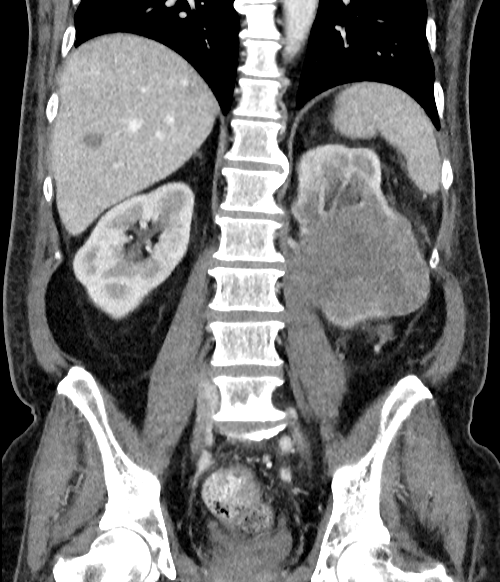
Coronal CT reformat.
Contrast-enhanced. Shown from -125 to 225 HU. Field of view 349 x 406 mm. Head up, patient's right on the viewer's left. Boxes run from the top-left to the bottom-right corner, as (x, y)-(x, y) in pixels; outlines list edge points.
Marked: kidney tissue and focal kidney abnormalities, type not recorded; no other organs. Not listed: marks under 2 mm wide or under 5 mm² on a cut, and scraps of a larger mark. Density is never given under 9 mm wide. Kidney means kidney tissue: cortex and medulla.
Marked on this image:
Right kidney tissue: outline (175, 182) (184, 182) (189, 186) (194, 194) (195, 199) (194, 213) (191, 225) (191, 236) (185, 255) (169, 277) (129, 315) (123, 319) (113, 318) (91, 299) (86, 288) (77, 279) (73, 267) (73, 261) (76, 254) (85, 244) (99, 221) (115, 206) (138, 195) (150, 193) (168, 183). Left kidney tissue: outline (327, 143) (339, 143) (348, 148) (369, 148) (376, 152) (381, 164) (381, 188) (391, 206) (393, 214) (387, 214) (384, 212) (382, 208) (376, 206) (340, 205) (332, 209) (329, 209) (327, 210) (331, 213) (330, 215) (316, 216) (309, 219) (300, 220) (298, 222) (295, 221) (292, 215) (292, 204) (299, 189) (299, 161) (301, 157) (311, 149).
The left kidney has a focal lesion of 103 by 90 mm, outline (338, 205) (377, 206) (383, 208) (385, 212) (388, 214) (405, 217) (409, 221) (411, 226) (415, 230) (414, 234) (419, 241) (421, 250) (424, 254) (427, 274) (426, 277) (428, 281) (427, 294) (420, 306) (415, 311) (404, 315) (385, 317) (357, 328) (341, 328) (329, 323) (319, 312) (302, 303) (297, 297) (297, 294) (291, 282) (289, 261) (293, 256) (292, 242) (297, 239) (297, 227) (300, 224) (298, 221) (315, 216) (329, 215) (331, 214) (327, 210); attenuation near 60 HU, close to the kidney tissue beside it (about 55 HU). 8 by 7 mm focal lesion of the left kidney, at (378, 324)-(392, 337); on this cut it lies apart from the kidney tissue, which it reaches on other slices.
No focal abnormality is marked in the right kidney on this image.
Impression: two separate marked areas on this image, the largest 103 by 90 mm on the left.